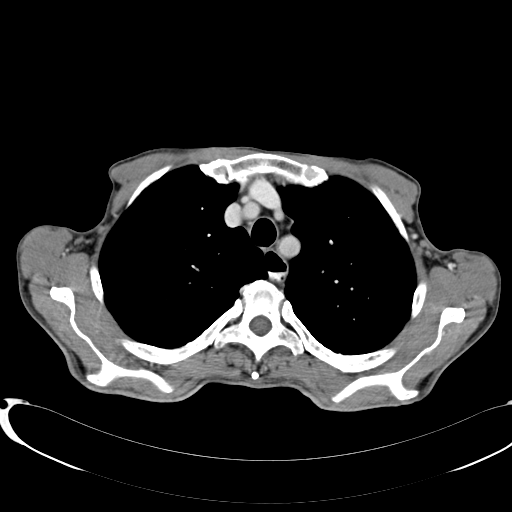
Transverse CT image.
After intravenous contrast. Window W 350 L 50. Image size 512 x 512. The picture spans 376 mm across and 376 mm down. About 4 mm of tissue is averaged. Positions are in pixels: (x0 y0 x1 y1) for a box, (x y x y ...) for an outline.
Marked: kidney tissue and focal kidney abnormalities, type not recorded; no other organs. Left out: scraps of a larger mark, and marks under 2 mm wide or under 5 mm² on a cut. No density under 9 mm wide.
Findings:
This slice is about 21 cm above the level of the kidneys and shows no kidney.